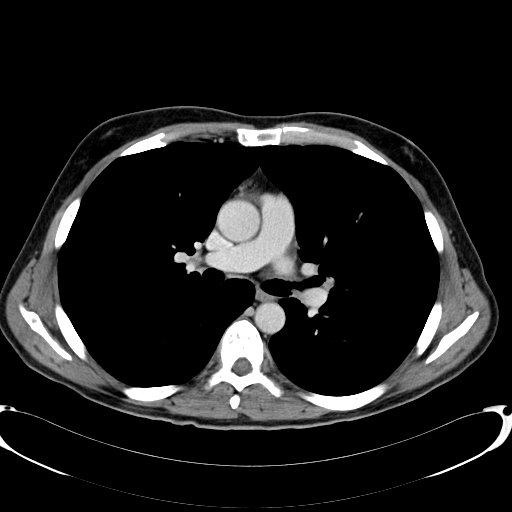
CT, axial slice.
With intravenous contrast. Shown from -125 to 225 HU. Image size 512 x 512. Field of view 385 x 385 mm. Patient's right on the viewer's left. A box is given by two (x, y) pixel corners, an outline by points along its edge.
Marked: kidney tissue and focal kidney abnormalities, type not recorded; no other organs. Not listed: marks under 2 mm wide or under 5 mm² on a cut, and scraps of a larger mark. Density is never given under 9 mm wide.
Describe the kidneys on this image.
This slice is roughly 17 cm above the level of the kidneys and shows no kidney.